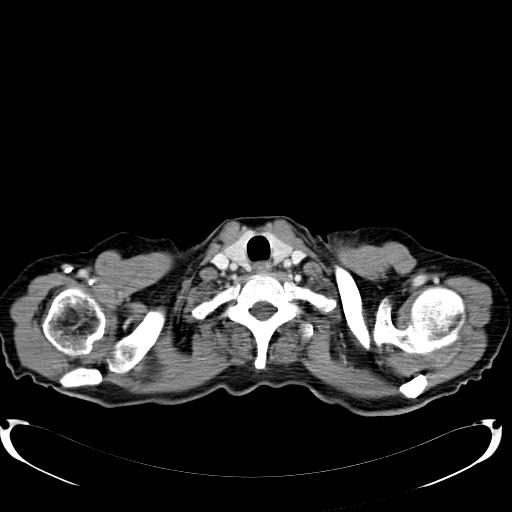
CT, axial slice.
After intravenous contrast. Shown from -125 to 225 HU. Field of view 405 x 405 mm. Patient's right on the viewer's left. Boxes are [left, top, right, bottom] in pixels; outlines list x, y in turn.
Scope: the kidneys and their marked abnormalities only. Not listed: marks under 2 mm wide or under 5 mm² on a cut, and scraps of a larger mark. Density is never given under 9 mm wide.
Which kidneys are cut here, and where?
The slice lies above the level of the kidney, by roughly 30 cm; no kidney tissue is cut.
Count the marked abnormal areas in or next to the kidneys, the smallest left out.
None.